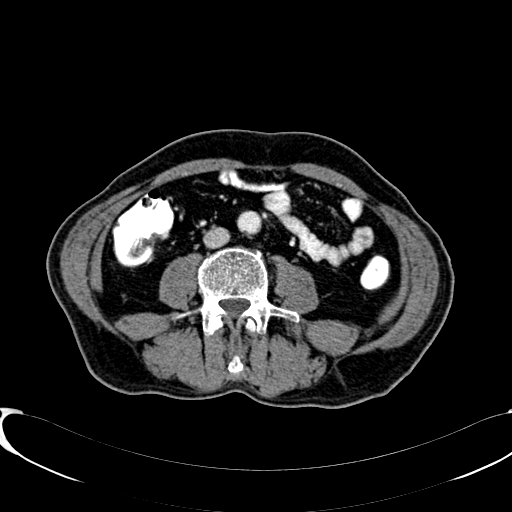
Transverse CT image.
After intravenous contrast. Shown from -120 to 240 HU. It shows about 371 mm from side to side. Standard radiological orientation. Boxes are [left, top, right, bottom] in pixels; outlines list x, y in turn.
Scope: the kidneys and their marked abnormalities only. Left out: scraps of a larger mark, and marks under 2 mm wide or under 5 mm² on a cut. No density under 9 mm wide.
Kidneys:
The slice lies below the level of the kidneys, by less than 3 cm; no kidney tissue is cut.